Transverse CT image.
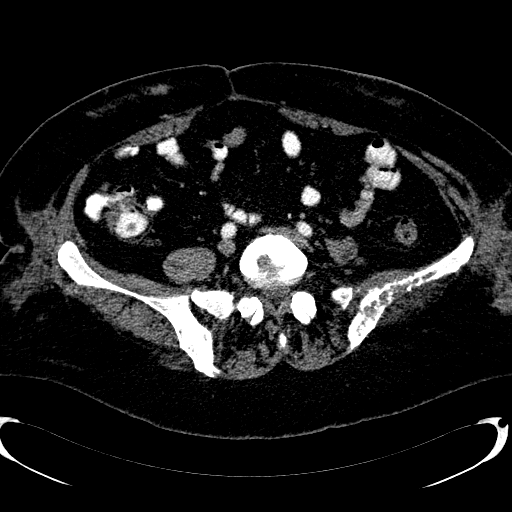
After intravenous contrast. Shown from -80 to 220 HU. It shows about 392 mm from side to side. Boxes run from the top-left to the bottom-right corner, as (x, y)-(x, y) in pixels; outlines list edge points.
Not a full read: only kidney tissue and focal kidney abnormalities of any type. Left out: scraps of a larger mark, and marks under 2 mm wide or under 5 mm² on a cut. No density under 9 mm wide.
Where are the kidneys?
The slice lies below the level of the kidneys, by roughly 6 cm; no kidney tissue is cut.
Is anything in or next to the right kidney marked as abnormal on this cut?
No.
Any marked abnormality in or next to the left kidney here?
No.